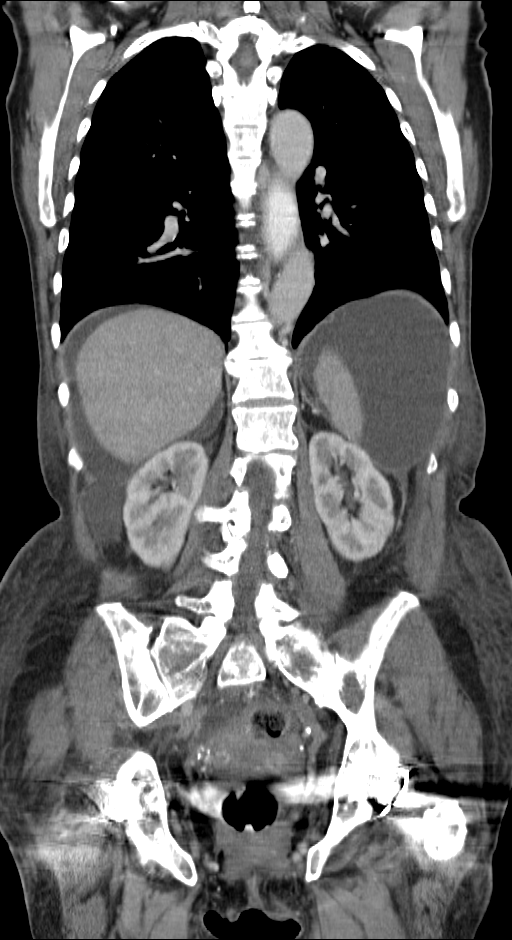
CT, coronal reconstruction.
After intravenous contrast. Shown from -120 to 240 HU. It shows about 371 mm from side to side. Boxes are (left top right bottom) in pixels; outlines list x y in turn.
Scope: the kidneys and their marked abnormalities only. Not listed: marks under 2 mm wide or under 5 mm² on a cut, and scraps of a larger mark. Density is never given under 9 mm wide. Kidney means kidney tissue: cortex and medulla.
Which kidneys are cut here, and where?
Right kidney tissue: (122 436 210 570). Left kidney tissue: (307 431 396 562).
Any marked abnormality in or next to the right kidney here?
No. No focal abnormality is marked in the right kidney on this image.
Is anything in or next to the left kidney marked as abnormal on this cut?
No. The left kidney shows no marked abnormality here.